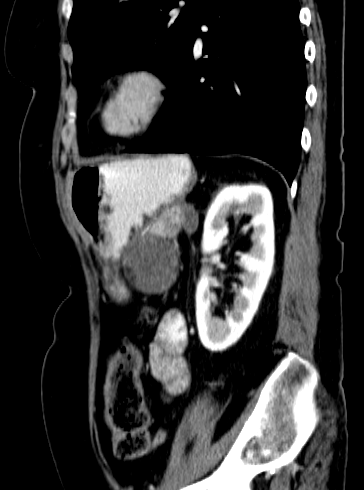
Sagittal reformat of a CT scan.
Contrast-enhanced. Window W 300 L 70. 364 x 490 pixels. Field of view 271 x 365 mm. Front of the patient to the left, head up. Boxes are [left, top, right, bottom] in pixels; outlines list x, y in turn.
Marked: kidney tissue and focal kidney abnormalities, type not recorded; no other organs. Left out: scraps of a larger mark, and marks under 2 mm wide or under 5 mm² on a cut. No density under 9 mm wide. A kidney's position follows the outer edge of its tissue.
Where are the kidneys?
Left kidney tissue: outline [250, 183, 260, 183, 265, 185, 269, 190, 273, 201, 273, 269, 261, 301, 259, 303, 257, 312, 255, 313, 253, 319, 245, 332, 234, 344, 227, 349, 222, 352, 212, 352, 205, 348, 200, 340, 196, 320, 196, 288, 203, 272, 208, 269, 208, 275, 210, 277, 211, 295, 213, 298, 212, 314, 216, 317, 224, 318, 232, 305, 238, 289, 242, 284, 241, 275, 243, 269, 241, 264, 241, 256, 242, 254, 247, 252, 251, 247, 251, 236, 253, 234, 253, 229, 250, 224, 251, 216, 249, 214, 235, 214, 232, 210, 231, 210, 231, 214, 227, 219, 228, 232, 226, 238, 216, 251, 205, 254, 202, 251, 204, 222, 206, 219, 208, 208, 218, 193, 224, 187, 231, 185, 241, 186].
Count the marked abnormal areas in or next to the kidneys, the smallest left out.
None.
No focal abnormality is marked in the left kidney on this image.